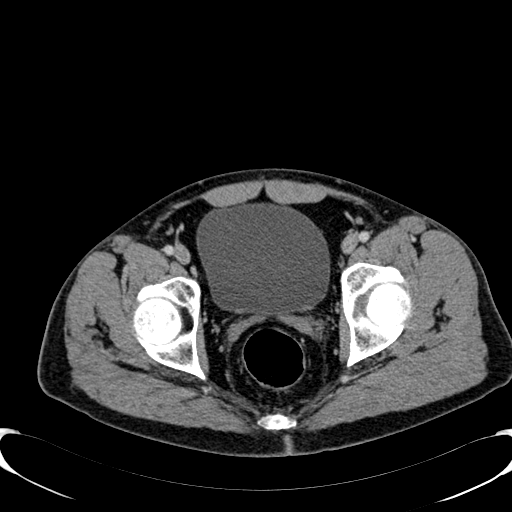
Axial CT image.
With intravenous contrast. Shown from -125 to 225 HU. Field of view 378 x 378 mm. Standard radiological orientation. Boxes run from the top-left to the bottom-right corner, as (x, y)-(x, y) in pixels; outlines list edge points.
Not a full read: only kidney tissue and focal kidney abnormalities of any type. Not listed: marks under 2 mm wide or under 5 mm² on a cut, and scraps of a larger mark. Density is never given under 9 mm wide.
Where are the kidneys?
No kidney is on this slice, which lies about 13 cm below the level of the kidney.
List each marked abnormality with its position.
None.